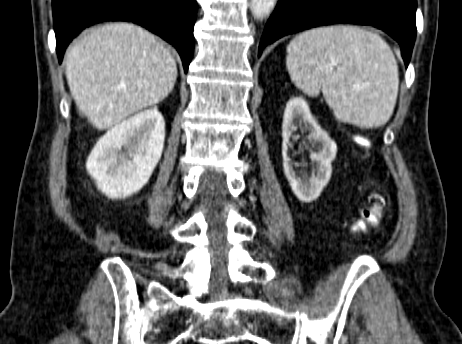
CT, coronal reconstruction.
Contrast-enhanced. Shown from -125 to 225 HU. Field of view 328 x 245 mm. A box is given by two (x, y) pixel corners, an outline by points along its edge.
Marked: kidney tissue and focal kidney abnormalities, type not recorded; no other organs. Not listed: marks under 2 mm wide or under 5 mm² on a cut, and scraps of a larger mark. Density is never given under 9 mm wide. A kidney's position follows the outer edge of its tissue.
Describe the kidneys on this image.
Right kidney tissue: outline (152, 108) (157, 108) (165, 120) (165, 145) (152, 175) (139, 190) (126, 198) (112, 198) (104, 194) (93, 181) (86, 170) (89, 154) (105, 136) (107, 131) (109, 131) (128, 118) (132, 118) (138, 114) (142, 114). Left kidney tissue: outline (293, 95) (300, 95) (302, 97) (303, 100) (309, 105) (318, 123) (323, 129) (329, 133) (331, 138) (337, 144) (336, 156) (331, 162) (332, 171) (330, 180) (323, 189) (320, 196) (311, 203) (304, 203) (293, 192) (288, 182) (283, 165) (283, 112).
No lesion is recorded in either kidney on this cut.